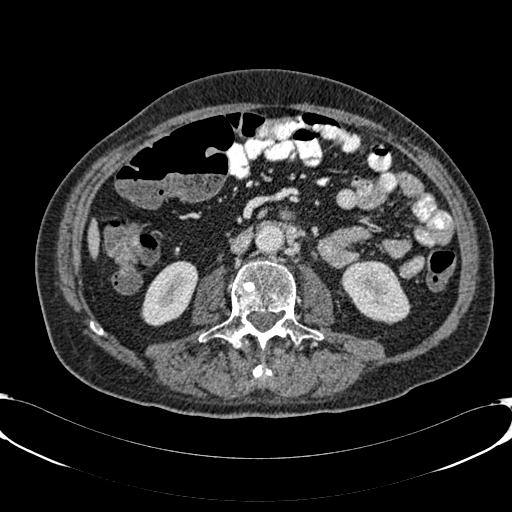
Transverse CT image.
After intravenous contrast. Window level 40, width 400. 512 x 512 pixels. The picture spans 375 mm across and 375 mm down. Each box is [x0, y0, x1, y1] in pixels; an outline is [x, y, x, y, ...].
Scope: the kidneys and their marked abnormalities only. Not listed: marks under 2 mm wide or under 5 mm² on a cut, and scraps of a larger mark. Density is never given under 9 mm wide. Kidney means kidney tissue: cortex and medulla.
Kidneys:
Right kidney tissue: outline [175, 262, 188, 262, 194, 266, 198, 273, 198, 279, 196, 280, 194, 291, 182, 315, 159, 326, 150, 324, 145, 321, 142, 314, 147, 292, 155, 278, 168, 265], cut through its lower pole. Left kidney tissue: outline [361, 262, 381, 262, 391, 268, 395, 273, 405, 295, 409, 300, 409, 312, 403, 320, 400, 322, 389, 323, 369, 318, 359, 310, 350, 297, 344, 292, 342, 287, 342, 279, 346, 270, 350, 266]; the slice crosses its lower pole.
No focal abnormality is marked in either kidney on this image.